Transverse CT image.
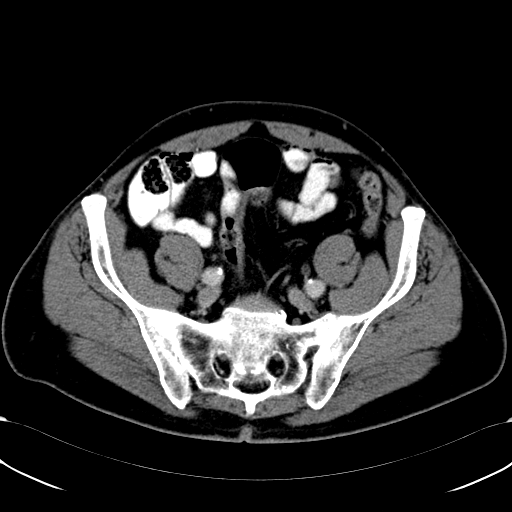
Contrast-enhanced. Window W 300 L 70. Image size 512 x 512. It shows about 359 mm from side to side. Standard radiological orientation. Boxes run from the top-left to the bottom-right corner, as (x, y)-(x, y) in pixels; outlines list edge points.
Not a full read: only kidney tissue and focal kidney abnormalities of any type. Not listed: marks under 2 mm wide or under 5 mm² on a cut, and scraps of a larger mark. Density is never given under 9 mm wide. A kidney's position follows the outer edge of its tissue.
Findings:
No kidney is on this slice, which lies roughly 7 cm below the level of the kidneys.